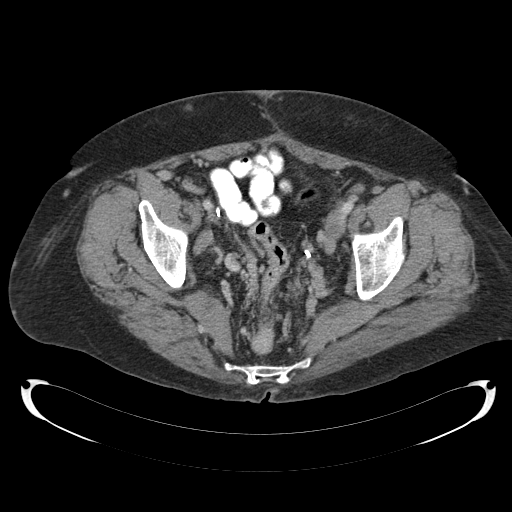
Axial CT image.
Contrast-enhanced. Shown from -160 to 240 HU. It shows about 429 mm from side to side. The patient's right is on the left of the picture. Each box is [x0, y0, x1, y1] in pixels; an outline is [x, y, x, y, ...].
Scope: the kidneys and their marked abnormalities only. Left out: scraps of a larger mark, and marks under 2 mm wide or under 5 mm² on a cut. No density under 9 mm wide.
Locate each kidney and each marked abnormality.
This slice is roughly 13 cm below the level of the kidney and shows no kidney.